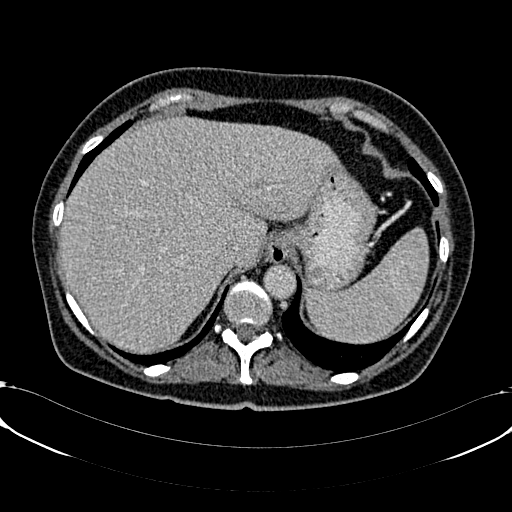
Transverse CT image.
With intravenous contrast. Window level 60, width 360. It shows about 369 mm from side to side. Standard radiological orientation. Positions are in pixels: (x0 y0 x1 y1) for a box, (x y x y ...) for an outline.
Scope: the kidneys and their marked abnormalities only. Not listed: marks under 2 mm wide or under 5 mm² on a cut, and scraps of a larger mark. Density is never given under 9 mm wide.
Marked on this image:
This slice is about 3 cm above the level of the kidneys and shows no kidney.